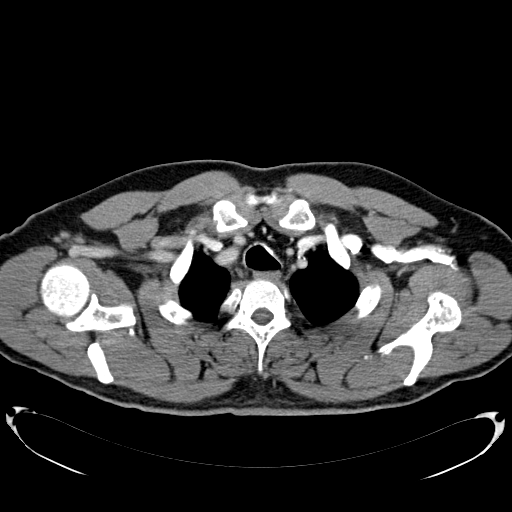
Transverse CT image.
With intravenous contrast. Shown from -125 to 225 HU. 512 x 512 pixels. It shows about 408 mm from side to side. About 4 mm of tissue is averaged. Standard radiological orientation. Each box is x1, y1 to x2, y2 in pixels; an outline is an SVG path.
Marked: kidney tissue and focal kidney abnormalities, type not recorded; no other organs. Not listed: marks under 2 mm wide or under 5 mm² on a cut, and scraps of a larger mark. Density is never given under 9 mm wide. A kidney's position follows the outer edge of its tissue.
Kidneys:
No kidney is on this slice, which lies about 29 cm above the level of the kidneys.